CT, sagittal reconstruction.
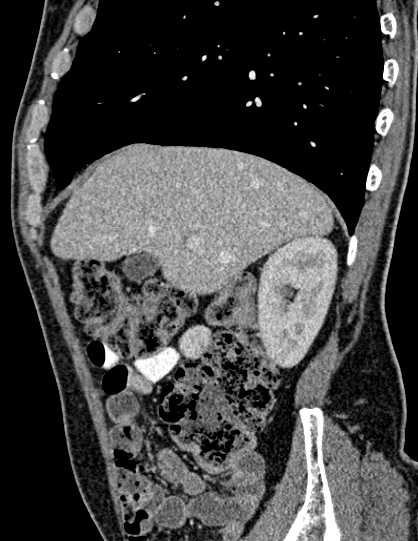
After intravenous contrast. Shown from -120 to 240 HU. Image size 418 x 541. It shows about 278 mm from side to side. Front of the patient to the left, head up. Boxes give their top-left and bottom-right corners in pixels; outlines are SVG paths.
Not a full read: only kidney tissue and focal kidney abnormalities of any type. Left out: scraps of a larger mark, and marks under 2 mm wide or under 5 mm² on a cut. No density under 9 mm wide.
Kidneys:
Right kidney tissue: outline M310 236L319 239L328 240L334 245L337 251L338 258L337 281L335 283L334 294L329 303L328 311L323 318L322 326L317 332L316 337L311 342L310 349L305 354L304 358L297 364L285 368L283 366L277 365L265 355L266 349L263 343L262 331L260 328L259 306V291L260 279L262 277V268L269 257L277 250L295 240L304 239Z.
No lesion is recorded in the right kidney on this cut.